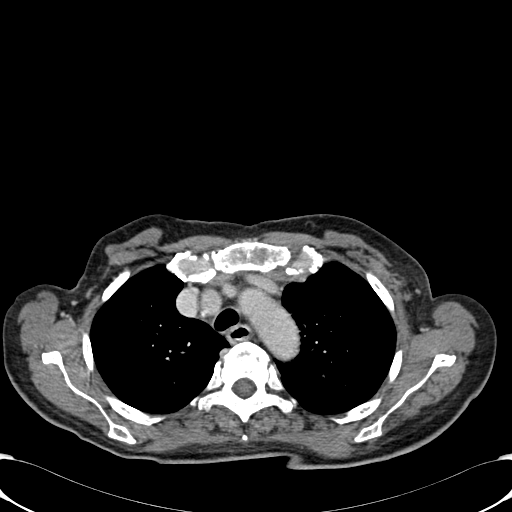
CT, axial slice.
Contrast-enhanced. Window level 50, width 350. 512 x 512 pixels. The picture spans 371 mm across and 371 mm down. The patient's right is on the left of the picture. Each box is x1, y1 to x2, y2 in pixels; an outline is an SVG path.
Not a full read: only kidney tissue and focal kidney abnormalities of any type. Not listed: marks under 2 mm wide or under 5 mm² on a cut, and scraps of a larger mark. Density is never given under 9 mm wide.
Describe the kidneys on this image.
No kidney is on this slice, which lies about 24 cm above the level of the kidneys.